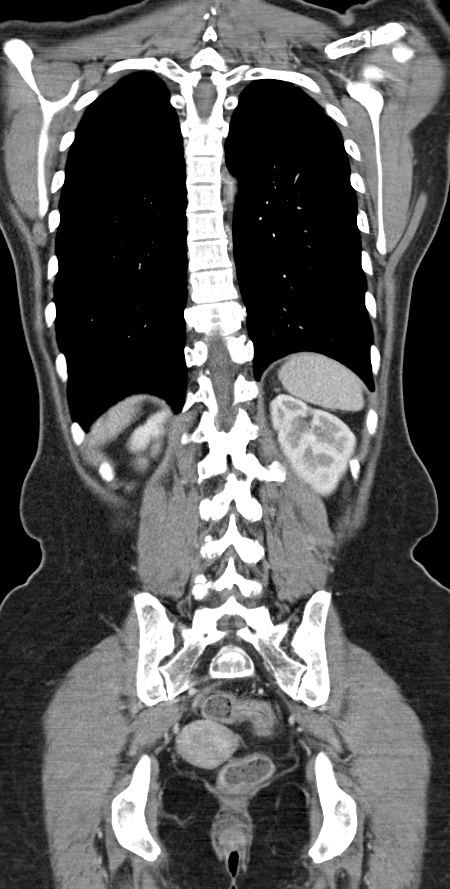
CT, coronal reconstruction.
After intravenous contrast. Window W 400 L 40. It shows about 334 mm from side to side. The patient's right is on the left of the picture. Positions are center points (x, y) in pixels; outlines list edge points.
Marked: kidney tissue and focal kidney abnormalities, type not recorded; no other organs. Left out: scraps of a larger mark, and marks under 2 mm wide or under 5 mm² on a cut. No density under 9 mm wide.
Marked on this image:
Right kidney tissue: outline (158, 413) (164, 414) (165, 418) (165, 425) (162, 437) (161, 438) (154, 437) (150, 440) (149, 443) (142, 450) (135, 451) (128, 445) (130, 442) (132, 436) (153, 415). Left kidney tissue: outline (282, 394) (292, 396) (300, 400) (313, 411) (322, 410) (331, 414) (339, 419) (355, 437) (355, 445) (352, 450) (351, 456) (347, 461) (345, 470) (340, 476) (338, 483) (333, 491) (328, 493) (318, 492) (308, 483) (303, 481) (301, 476) (294, 469) (291, 461) (285, 454) (286, 451) (281, 445) (278, 436) (278, 431) (272, 419) (273, 401) (277, 396).
No focal abnormality is marked in either kidney on this image.